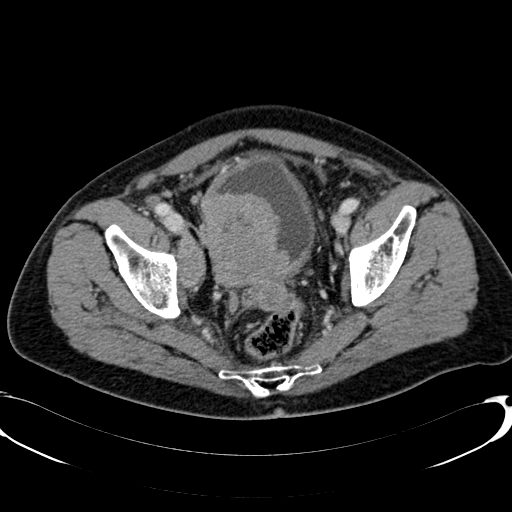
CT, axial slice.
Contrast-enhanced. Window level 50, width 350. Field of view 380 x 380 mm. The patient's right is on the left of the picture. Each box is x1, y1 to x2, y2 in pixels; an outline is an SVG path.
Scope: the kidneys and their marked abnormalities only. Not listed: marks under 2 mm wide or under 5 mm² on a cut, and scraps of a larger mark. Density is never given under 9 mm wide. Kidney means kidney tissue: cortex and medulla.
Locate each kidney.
No kidney is on this slice, which lies roughly 14 cm below the level of the kidneys.
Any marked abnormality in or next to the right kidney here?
No.
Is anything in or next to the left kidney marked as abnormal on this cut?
No.